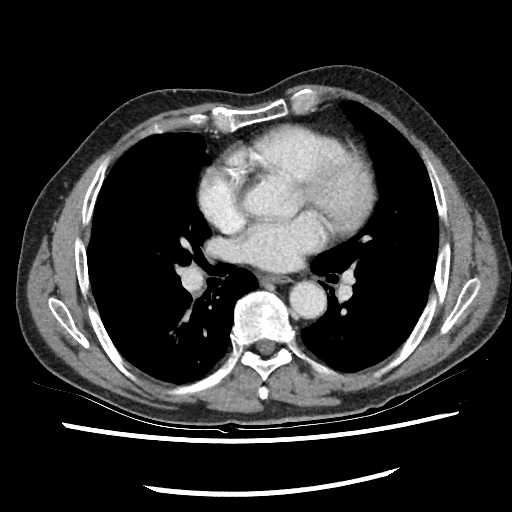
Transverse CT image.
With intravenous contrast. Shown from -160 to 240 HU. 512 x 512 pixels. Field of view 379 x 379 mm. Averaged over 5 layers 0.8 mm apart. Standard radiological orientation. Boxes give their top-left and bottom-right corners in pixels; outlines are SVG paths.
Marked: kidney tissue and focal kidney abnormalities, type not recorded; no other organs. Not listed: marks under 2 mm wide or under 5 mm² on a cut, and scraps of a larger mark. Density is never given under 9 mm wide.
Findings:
The slice lies above the level of the kidneys, by about 14 cm; no kidney tissue is cut.